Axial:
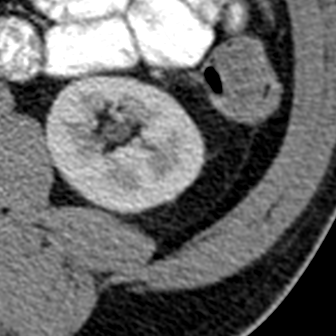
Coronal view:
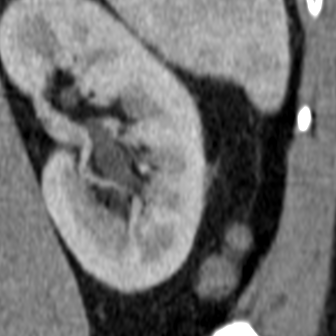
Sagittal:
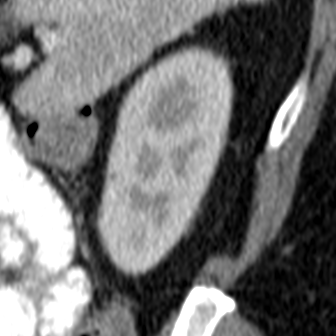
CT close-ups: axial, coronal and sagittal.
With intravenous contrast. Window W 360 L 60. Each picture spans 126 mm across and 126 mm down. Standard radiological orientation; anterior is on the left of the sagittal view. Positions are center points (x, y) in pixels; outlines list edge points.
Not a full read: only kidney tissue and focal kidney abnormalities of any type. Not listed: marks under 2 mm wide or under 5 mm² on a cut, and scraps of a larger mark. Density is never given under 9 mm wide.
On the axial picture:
Left kidney tissue: outline (89, 77) (127, 77) (129, 79) (136, 79) (138, 81) (146, 82) (152, 86) (159, 86) (163, 88) (168, 95) (180, 102) (183, 110) (190, 119) (194, 121) (201, 133) (201, 140) (203, 142) (203, 166) (199, 172) (198, 178) (191, 183) (177, 199) (172, 199) (164, 203) (158, 203) (150, 210) (141, 210) (139, 212) (118, 212) (116, 210) (107, 210) (105, 208) (101, 208) (99, 204) (87, 199) (79, 191) (79, 189) (77, 187) (73, 187) (65, 179) (63, 173) (56, 168) (54, 164) (54, 157) (49, 147) (49, 112) (56, 96) (59, 95) (68, 84) (80, 79) (87, 79).
The left kidney shows no marked focal lesion here.
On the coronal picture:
Left kidney tissue: outline (15, 0) (89, 0) (101, 6) (106, 13) (114, 17) (124, 28) (131, 32) (138, 42) (147, 49) (154, 60) (161, 64) (174, 78) (180, 82) (196, 106) (201, 126) (201, 138) (206, 170) (205, 193) (201, 220) (194, 244) (190, 248) (182, 267) (162, 285) (155, 286) (146, 292) (139, 294) (120, 294) (109, 287) (104, 286) (96, 278) (89, 275) (81, 266) (76, 257) (71, 253) (57, 228) (50, 213) (47, 203) (47, 196) (45, 193) (45, 169) (49, 159) (57, 151) (67, 151) (73, 162) (80, 169) (86, 170) (100, 179) (92, 188) (92, 196) (95, 203) (106, 214) (112, 214) (121, 221) (128, 220) (132, 214) (142, 206) (143, 196) (152, 176) (152, 171) (147, 164) (147, 150) (145, 145) (142, 142) (133, 140) (127, 132) (130, 124) (130, 120) (128, 117) (117, 104) (103, 108) (92, 101) (90, 96) (81, 88) (77, 77) (74, 74) (67, 70) (56, 70) (49, 80) (43, 97) (33, 97) (25, 94) (14, 83) (11, 76) (5, 69) (0, 52) (0, 22) (5, 9).
No focal abnormality is marked in the left kidney on this image.
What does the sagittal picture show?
Left kidney tissue: outline (192, 49) (196, 49) (199, 52) (212, 53) (220, 60) (225, 61) (229, 67) (229, 74) (232, 83) (232, 107) (226, 146) (221, 153) (210, 186) (204, 193) (195, 218) (189, 225) (183, 237) (153, 269) (141, 275) (130, 275) (117, 268) (110, 255) (102, 246) (99, 233) (99, 208) (104, 191) (104, 184) (108, 177) (108, 166) (111, 157) (111, 150) (115, 140) (118, 118) (120, 111) (134, 86) (149, 70) (160, 62) (165, 61) (178, 53) (189, 52).
No focal abnormality is marked in the left kidney on this image.